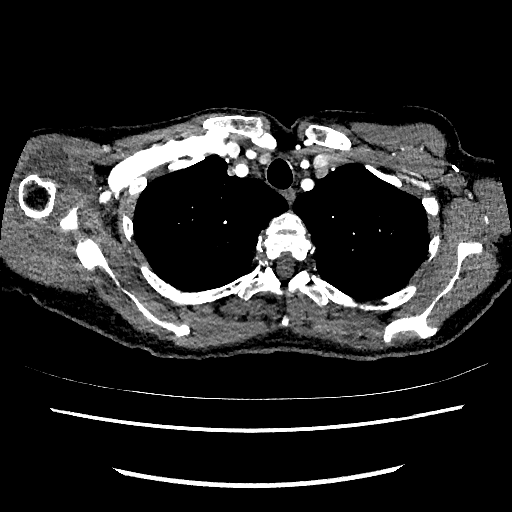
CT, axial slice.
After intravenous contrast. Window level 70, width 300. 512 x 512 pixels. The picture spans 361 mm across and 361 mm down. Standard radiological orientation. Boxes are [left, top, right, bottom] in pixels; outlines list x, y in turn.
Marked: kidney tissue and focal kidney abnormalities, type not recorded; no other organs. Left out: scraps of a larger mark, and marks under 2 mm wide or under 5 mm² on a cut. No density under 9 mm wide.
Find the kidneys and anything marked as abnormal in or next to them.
This slice is roughly 19 cm above the level of the kidneys and shows no kidney.